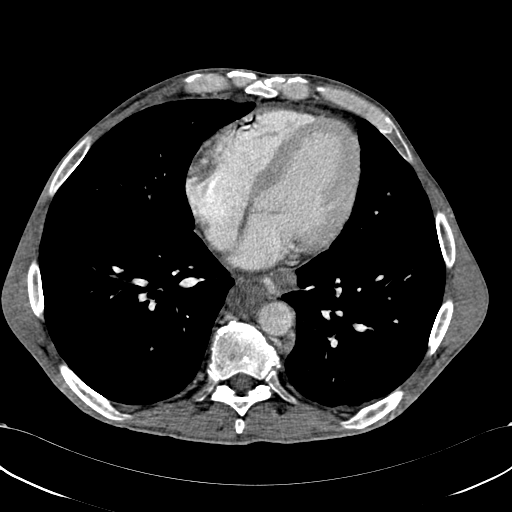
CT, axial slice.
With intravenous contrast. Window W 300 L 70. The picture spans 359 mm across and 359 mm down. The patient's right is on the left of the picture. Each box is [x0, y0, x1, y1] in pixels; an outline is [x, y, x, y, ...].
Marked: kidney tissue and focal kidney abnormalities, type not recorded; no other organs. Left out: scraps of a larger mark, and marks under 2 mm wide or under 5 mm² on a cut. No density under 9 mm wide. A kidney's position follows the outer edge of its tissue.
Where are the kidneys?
The slice lies above the level of the kidney, by about 13 cm; no kidney tissue is cut.
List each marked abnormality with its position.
None.